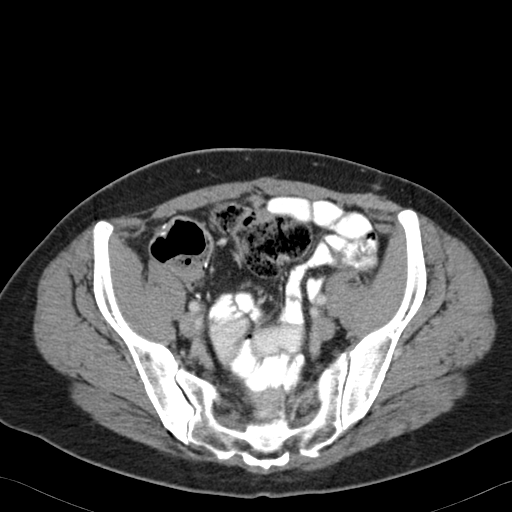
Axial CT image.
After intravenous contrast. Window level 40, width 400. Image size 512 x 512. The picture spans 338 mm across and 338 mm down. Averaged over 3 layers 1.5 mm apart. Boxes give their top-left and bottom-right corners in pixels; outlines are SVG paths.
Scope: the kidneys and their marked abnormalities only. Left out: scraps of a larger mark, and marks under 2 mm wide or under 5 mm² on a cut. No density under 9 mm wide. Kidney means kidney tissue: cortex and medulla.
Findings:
No kidney is on this slice, which lies about 9 cm below the level of the kidneys.